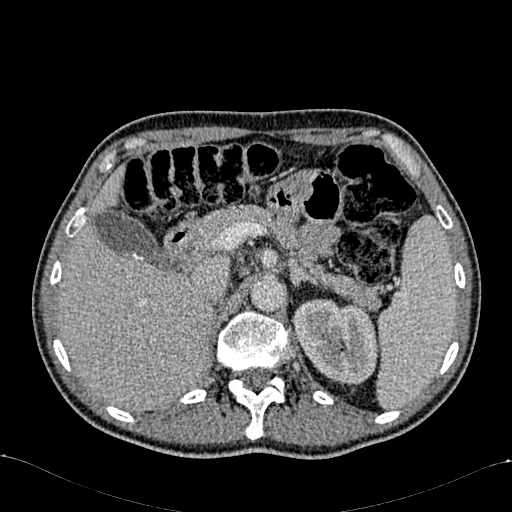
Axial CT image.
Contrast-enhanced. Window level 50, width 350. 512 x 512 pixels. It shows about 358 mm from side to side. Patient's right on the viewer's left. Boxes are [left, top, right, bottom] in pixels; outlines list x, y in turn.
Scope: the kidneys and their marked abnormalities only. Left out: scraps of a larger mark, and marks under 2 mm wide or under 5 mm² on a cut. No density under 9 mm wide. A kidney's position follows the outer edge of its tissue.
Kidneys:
The right kidney is not seen on this cut. Left kidney tissue: outline [317, 299, 330, 300, 341, 309, 346, 306, 358, 306, 361, 309, 365, 310, 366, 314, 369, 316, 370, 321, 372, 322, 376, 340, 376, 366, 372, 375, 360, 385, 348, 385, 347, 383, 336, 382, 335, 380, 329, 379, 327, 376, 323, 375, 310, 362, 310, 360, 306, 356, 305, 350, 301, 347, 298, 339, 297, 341, 296, 330, 293, 322, 296, 310, 303, 303]; the slice crosses its upper third.
No abnormality is recorded in the left kidney on this cut.